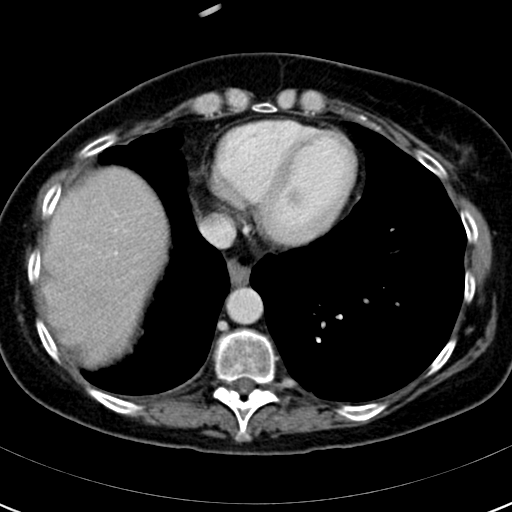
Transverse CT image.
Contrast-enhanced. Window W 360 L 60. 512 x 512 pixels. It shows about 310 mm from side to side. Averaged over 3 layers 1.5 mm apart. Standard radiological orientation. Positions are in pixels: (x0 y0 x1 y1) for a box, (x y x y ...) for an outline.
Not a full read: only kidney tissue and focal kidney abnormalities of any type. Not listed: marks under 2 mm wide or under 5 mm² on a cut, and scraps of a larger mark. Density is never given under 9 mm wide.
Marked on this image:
The slice lies above the level of the kidneys, by about 6 cm; no kidney tissue is cut.